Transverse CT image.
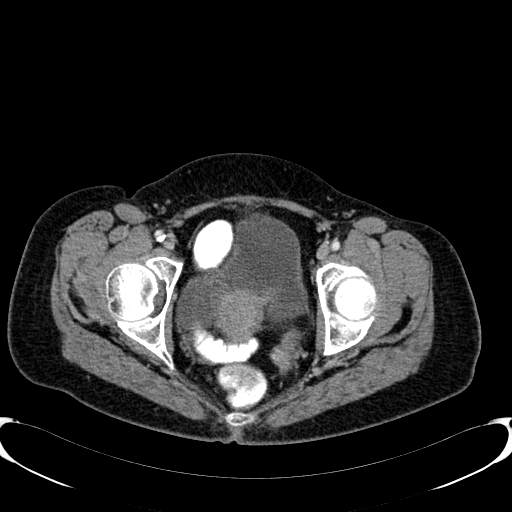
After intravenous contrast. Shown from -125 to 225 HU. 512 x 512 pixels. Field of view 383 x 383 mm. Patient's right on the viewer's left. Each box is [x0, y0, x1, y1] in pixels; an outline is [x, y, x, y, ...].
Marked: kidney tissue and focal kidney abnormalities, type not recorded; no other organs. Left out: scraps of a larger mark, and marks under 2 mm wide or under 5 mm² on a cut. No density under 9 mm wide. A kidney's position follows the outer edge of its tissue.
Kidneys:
No kidney is on this slice, which lies about 15 cm below the level of the kidneys.